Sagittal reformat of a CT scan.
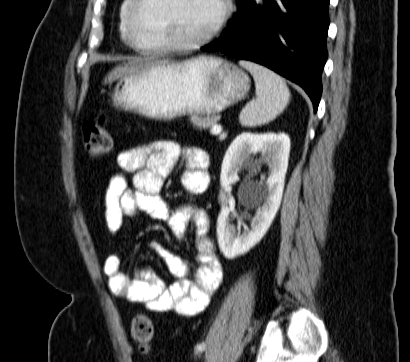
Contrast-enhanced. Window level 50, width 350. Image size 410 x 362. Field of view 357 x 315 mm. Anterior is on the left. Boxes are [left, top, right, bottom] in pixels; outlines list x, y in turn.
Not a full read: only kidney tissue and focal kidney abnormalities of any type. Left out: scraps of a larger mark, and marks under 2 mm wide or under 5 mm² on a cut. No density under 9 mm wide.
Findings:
Left kidney tissue: outline [244, 132, 286, 133, 290, 139, 291, 148, 290, 155, 288, 158, 288, 166, 280, 206, 270, 227, 263, 238, 255, 246, 246, 253, 237, 256, 233, 259, 228, 259, 220, 251, 217, 237, 217, 222, 221, 209, 219, 198, 221, 190, 221, 165, 223, 163, 224, 156, 228, 147, 236, 136].
Area marked in the left renal sinus, outline [250, 173, 256, 173, 252, 178, 253, 179, 255, 179, 265, 185, 265, 189, 263, 191, 263, 195, 265, 198, 259, 203, 257, 207, 252, 209, 245, 209, 242, 204, 238, 201, 237, 190, 244, 181, 243, 178, 246, 177]; possibly part of the collecting system rather than a lesion; about 10 HU inside, near water density.